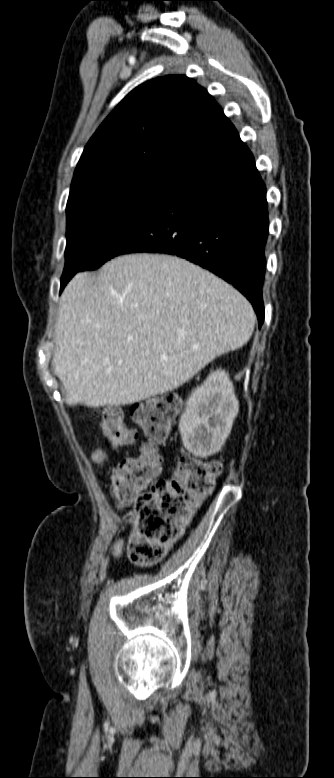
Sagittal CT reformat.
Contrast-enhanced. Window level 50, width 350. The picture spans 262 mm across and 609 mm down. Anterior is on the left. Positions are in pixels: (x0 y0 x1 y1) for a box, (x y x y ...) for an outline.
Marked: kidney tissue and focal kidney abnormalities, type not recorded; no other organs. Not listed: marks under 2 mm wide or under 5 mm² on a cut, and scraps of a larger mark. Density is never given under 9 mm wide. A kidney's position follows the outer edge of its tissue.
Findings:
The right renal parenchyma is at (178 371 241 460).
No focal abnormality is marked in the right kidney on this image.